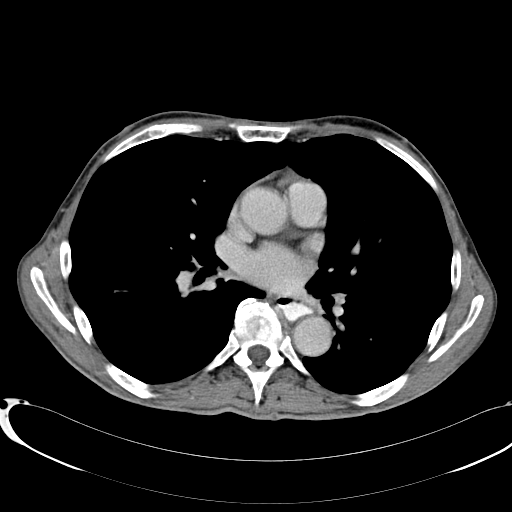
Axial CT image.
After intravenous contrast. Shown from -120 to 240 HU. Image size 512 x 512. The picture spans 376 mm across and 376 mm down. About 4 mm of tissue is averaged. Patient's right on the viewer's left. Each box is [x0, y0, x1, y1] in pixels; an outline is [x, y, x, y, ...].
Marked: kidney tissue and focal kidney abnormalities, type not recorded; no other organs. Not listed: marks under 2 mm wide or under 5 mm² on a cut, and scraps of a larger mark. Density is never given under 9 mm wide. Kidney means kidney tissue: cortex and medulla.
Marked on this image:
This slice is about 12 cm above the level of the kidneys and shows no kidney.